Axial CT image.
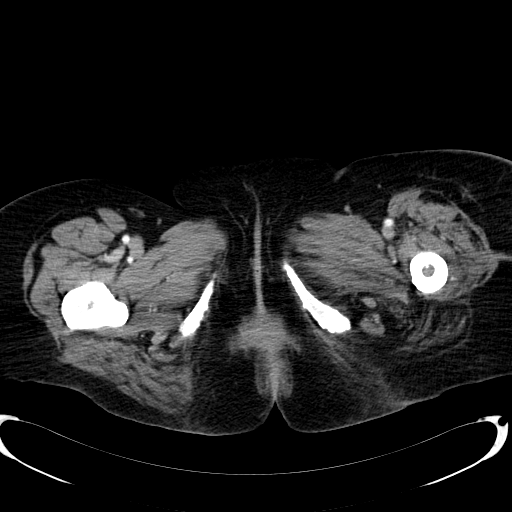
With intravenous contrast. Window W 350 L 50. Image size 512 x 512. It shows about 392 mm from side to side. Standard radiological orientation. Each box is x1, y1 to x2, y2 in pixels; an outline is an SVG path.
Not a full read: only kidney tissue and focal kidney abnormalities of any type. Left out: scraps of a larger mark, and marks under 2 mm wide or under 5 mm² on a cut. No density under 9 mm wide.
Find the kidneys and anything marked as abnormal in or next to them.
This slice is about 25 cm below the level of the kidneys and shows no kidney.